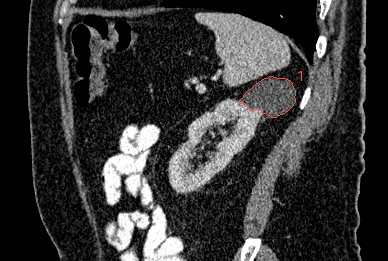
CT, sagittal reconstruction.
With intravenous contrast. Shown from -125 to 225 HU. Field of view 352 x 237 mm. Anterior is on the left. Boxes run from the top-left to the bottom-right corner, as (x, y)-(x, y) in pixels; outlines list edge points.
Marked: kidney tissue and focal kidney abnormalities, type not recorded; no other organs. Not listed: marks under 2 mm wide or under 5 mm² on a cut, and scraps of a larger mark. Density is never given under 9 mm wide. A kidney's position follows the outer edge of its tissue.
Left kidney tissue: outline (229, 99) (236, 99) (244, 103) (251, 109) (258, 108) (262, 110) (262, 118) (256, 125) (256, 132) (254, 136) (234, 156) (229, 164) (208, 182) (202, 185) (197, 190) (188, 193) (177, 193) (170, 182) (169, 164) (174, 154) (189, 139) (188, 130) (190, 127) (190, 123) (202, 116) (204, 113) (214, 110) (218, 103).
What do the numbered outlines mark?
1. Focal lesion of the left kidney, posterior part, 5.0 x 3.5 cm, attenuation near 5 HU, hypodense to the adjacent parenchyma (115 HU).